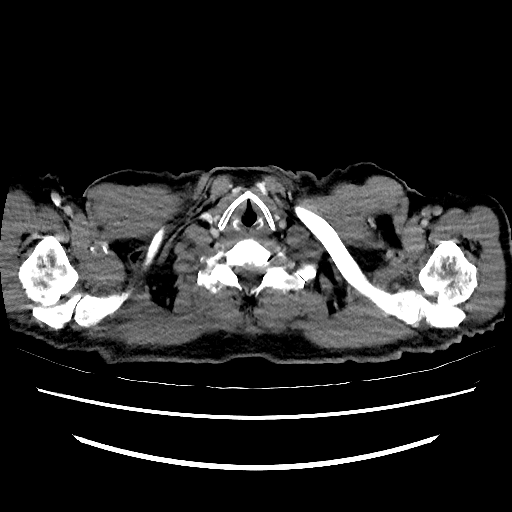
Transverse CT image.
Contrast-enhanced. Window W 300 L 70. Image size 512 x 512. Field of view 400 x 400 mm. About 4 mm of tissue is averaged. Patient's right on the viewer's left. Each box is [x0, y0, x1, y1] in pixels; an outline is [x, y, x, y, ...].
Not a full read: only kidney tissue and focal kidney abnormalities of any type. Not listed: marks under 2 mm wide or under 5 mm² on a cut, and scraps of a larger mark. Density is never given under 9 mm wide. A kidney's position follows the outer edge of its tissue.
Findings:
The slice lies above the level of the kidneys, by roughly 25 cm; no kidney tissue is cut.